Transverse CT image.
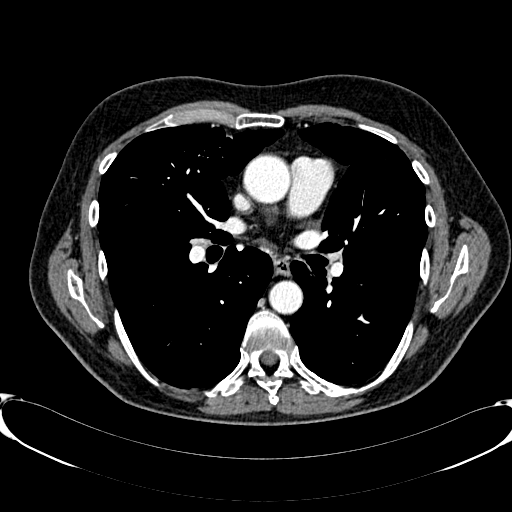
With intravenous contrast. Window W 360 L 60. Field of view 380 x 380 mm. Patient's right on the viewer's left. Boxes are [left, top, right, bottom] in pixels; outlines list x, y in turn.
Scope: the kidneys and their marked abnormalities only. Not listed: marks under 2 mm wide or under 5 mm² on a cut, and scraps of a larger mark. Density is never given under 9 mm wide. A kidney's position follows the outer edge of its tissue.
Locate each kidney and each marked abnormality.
No kidney is on this slice, which lies roughly 18 cm above the level of the kidneys.